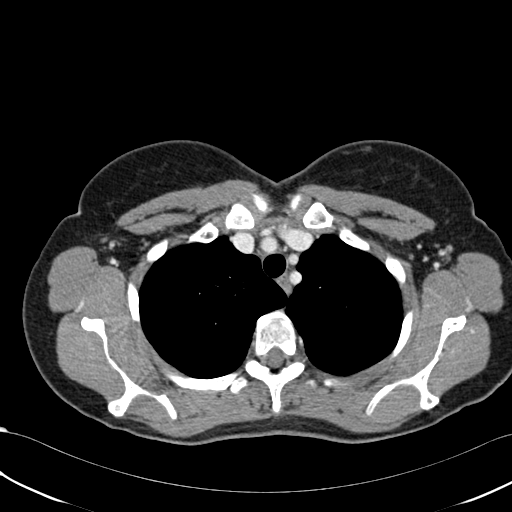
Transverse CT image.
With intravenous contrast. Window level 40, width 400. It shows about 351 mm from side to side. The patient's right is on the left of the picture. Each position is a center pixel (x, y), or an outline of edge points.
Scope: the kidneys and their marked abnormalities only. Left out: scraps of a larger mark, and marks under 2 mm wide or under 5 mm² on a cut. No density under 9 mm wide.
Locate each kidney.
This slice is roughly 19 cm above the level of the kidneys and shows no kidney.
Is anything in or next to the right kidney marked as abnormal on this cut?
No.
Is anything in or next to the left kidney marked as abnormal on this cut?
No.